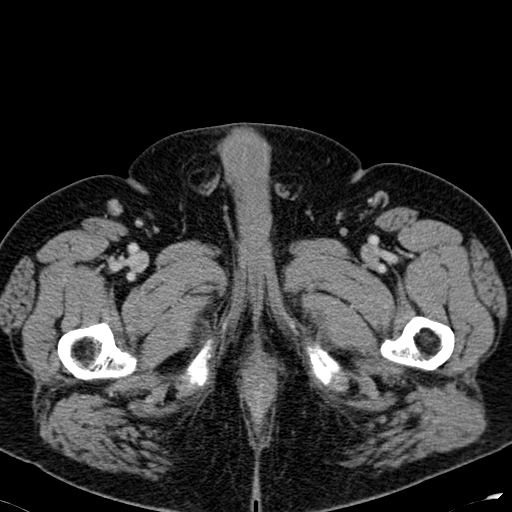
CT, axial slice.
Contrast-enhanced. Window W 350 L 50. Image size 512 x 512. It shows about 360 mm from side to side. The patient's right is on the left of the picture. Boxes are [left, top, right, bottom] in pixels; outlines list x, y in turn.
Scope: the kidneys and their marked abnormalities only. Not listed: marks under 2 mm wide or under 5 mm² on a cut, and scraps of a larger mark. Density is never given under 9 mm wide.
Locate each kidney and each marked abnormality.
The slice lies below the level of the kidneys, by roughly 26 cm; no kidney tissue is cut.